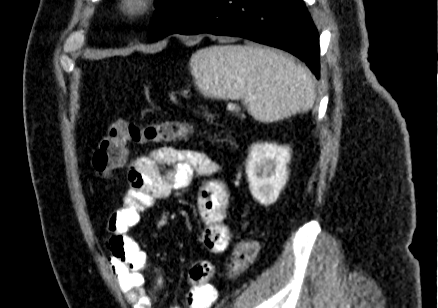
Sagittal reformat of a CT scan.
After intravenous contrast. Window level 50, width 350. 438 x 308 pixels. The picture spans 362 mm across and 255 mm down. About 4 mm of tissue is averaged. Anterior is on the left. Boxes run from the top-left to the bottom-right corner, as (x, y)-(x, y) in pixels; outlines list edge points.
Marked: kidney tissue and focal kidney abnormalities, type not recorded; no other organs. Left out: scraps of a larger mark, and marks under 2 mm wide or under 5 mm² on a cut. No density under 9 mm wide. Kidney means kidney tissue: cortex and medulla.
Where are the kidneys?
The left renal parenchyma is at (244, 139)-(295, 208).
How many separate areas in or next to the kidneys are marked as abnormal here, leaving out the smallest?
None.
No abnormality is recorded in the left kidney on this cut.